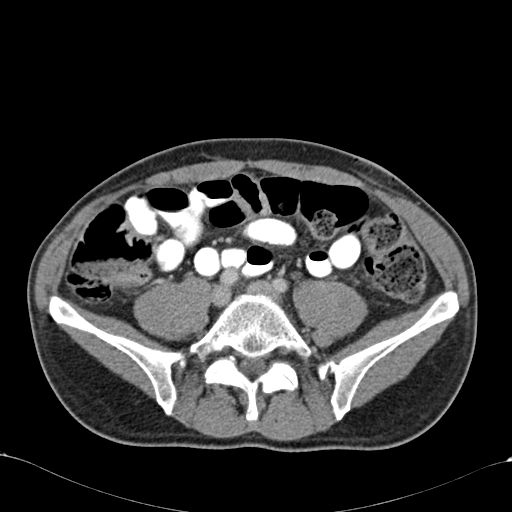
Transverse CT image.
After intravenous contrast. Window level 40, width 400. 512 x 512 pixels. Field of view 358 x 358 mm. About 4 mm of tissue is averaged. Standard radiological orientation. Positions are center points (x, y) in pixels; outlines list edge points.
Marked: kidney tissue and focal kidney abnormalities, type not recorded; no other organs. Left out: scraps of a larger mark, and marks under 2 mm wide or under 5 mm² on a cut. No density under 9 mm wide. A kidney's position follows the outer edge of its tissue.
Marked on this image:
This slice is roughly 4 cm below the level of the kidney and shows no kidney.